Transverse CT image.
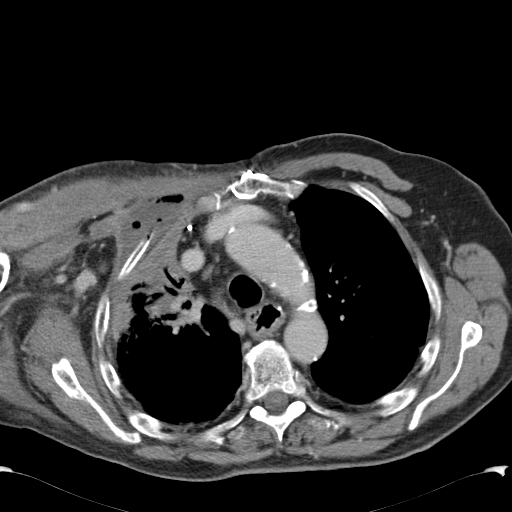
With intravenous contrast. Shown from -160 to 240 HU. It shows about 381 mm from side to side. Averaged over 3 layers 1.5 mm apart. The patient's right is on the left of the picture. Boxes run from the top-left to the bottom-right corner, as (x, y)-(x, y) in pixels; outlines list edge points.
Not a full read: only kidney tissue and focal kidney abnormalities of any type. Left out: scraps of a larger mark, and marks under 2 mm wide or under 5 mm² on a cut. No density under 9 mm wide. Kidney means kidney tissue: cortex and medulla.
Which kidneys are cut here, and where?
This slice is roughly 19 cm above the level of the kidneys and shows no kidney.
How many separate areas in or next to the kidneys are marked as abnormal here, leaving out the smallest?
None.